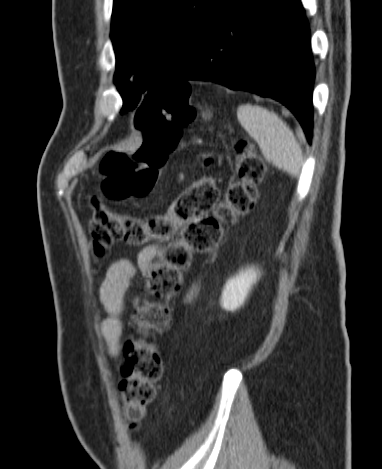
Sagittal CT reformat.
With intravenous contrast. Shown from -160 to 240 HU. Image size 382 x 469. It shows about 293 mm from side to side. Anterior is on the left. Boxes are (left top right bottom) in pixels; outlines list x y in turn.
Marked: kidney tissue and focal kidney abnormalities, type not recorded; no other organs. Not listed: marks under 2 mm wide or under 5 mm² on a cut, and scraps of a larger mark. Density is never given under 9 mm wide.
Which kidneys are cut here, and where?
Left kidney tissue: (219 266 262 313).
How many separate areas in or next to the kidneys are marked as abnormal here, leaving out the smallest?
None.
No lesion is recorded in the left kidney on this cut.